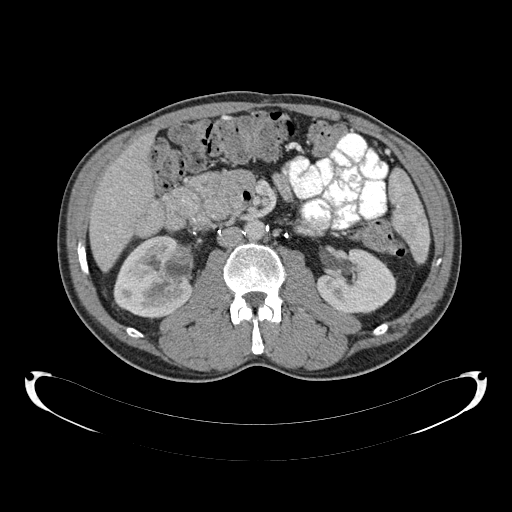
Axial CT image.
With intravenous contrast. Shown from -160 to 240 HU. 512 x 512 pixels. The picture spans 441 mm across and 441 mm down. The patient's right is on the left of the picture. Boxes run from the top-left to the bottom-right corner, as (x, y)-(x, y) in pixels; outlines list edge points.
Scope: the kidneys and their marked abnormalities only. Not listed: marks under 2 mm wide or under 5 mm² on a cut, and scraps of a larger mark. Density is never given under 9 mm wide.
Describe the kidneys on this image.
Right kidney tissue: in two parts, outline (160, 236) (173, 238) (180, 244) (174, 251) (174, 260) (167, 266) (165, 272) (166, 275) (169, 277) (186, 276) (192, 287) (191, 296) (181, 307) (168, 313) (163, 317) (142, 317) (126, 309) (121, 308) (115, 301) (114, 288) (118, 273) (120, 272) (123, 262) (129, 256) (129, 254) (145, 240) and (181, 253)-(196, 270), cut through its mid portion. Left kidney (315, 248)-(398, 315), at the level of its mid portion.
16 mm focal lesion of the right kidney, anteromedial part, at (172, 245)-(192, 262); about 60 HU inside, darker than the nearby kidney tissue (about 90 HU).
No focal abnormality is marked in the left kidney on this image.